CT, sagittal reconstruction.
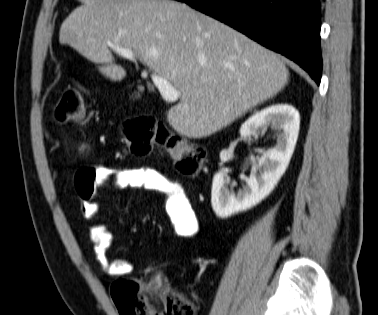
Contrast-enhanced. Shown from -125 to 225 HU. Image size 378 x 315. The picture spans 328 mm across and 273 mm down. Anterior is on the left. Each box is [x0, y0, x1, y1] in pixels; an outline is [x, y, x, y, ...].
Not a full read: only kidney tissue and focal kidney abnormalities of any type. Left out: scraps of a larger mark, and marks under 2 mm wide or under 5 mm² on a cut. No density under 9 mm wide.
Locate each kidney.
The right renal parenchyma is at [209, 102, 303, 220].
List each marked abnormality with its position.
No focal abnormality is marked in the right kidney on this image.